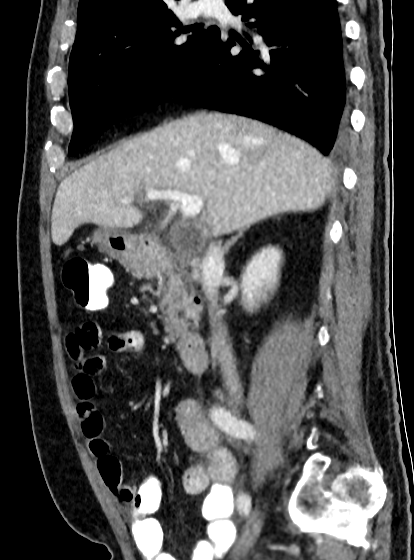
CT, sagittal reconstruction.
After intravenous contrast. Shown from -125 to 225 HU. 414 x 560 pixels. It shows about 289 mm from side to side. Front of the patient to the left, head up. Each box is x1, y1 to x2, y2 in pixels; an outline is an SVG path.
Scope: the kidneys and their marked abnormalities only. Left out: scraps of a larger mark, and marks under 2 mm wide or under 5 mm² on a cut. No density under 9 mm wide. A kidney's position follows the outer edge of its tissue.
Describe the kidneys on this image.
The right renal parenchyma is at x1=238 y1=244 x2=284 y2=313.
No focal abnormality is marked in the right kidney on this image.